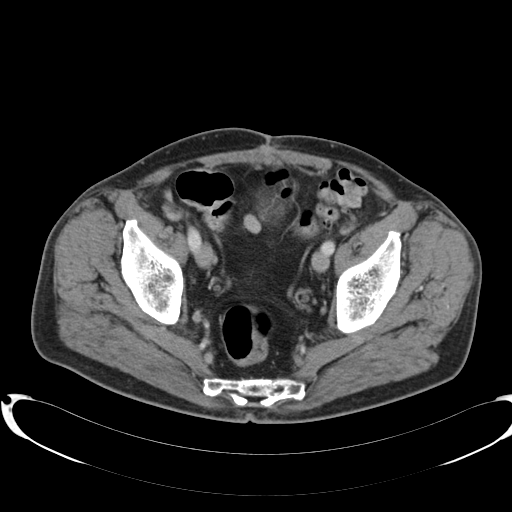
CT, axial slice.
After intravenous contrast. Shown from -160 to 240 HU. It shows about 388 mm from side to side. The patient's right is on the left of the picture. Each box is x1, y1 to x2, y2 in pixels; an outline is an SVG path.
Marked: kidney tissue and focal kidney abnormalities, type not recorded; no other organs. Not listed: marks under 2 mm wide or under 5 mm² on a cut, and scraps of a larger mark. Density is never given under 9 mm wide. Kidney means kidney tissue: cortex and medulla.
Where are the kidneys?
This slice is roughly 11 cm below the level of the kidneys and shows no kidney.
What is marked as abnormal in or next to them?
None.